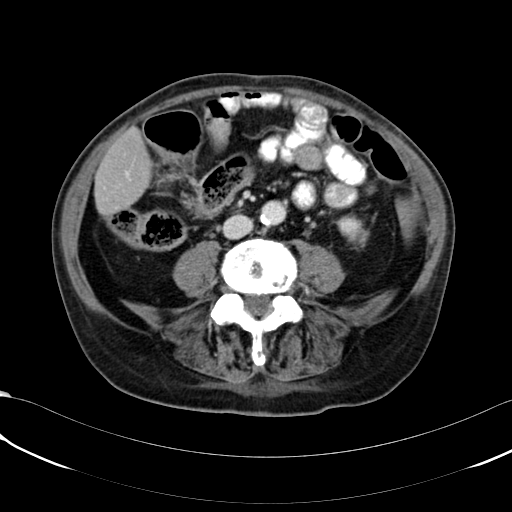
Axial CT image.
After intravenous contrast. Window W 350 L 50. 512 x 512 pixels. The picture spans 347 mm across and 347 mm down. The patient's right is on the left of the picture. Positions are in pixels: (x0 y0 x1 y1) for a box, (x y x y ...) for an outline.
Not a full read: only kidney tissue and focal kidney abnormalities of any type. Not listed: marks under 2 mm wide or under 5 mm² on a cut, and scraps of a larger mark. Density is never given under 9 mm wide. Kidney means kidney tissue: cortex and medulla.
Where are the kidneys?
No right kidney on this image. Left kidney tissue: (336 215 369 245).
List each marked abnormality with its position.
No abnormality is recorded in the left kidney on this cut.